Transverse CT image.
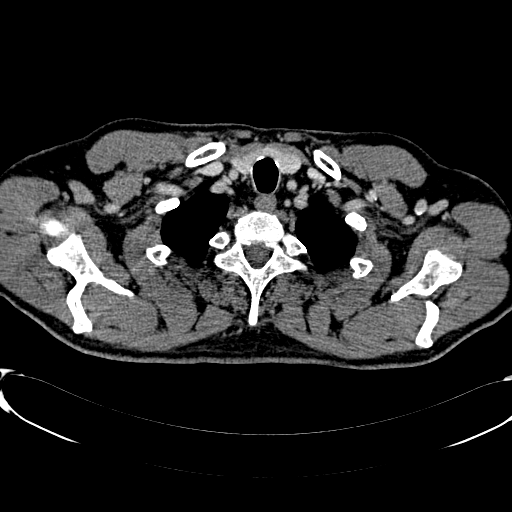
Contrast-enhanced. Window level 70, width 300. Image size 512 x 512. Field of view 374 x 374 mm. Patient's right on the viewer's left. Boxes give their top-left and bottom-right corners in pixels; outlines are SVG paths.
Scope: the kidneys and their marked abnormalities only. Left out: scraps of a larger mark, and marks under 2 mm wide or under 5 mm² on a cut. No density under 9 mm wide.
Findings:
The slice lies above the level of the kidneys, by roughly 25 cm; no kidney tissue is cut.